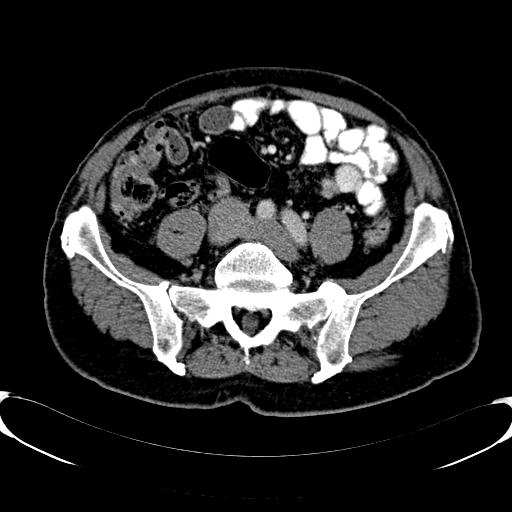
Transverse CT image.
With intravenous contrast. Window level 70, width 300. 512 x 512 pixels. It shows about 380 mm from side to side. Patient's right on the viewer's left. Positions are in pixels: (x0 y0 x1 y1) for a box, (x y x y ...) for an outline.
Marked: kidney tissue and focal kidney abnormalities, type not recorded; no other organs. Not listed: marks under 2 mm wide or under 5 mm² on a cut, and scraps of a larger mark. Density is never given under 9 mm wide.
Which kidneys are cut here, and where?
No kidney is on this slice, which lies roughly 5 cm below the level of the kidneys.
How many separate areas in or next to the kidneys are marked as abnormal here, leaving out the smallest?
None.